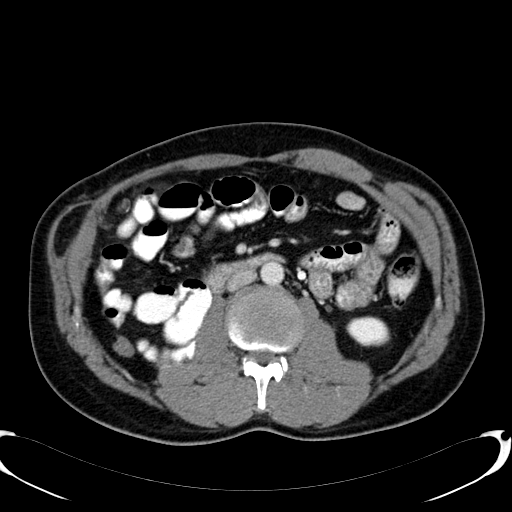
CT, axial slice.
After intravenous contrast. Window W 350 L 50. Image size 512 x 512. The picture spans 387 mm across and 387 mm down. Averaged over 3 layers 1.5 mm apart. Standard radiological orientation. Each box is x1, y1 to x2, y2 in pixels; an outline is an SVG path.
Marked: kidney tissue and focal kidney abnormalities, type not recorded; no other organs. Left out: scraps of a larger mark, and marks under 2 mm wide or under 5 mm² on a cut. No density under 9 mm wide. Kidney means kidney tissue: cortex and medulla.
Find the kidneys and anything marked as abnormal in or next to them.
The right kidney is not seen on this cut. Left kidney x1=346 y1=316 x2=390 y2=347; the slice crosses its lower pole.
No lesion is recorded in the left kidney on this cut.